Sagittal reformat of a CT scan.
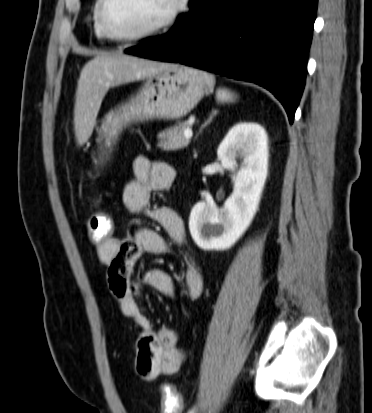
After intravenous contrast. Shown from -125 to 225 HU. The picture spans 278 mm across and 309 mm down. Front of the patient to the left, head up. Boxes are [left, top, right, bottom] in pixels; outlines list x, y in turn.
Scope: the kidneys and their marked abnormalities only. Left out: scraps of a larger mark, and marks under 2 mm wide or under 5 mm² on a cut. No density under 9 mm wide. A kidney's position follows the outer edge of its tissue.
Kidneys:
The left renal parenchyma is at [187, 120, 271, 253].
17 x 14 mm focal lesion of the left kidney, lower pole, at [200, 220, 225, 240]; attenuation near 15 HU, close to water in density, darker than the nearby kidney tissue (about 155 HU).